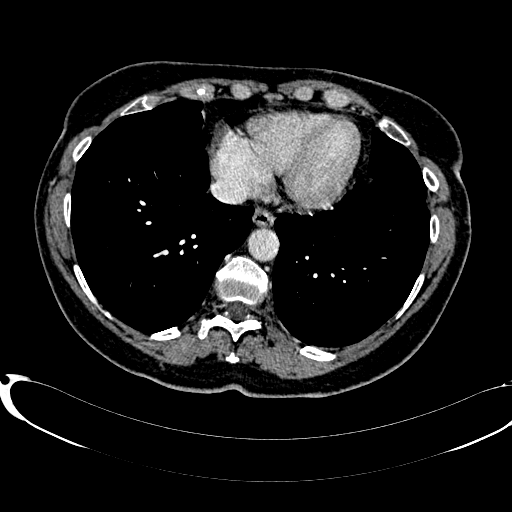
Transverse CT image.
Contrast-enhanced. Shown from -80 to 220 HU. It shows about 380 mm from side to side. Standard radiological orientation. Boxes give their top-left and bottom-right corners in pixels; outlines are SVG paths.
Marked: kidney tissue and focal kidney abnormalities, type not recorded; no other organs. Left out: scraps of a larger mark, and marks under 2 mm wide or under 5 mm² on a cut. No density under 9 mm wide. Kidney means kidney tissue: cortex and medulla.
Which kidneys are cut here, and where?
This slice is roughly 9 cm above the level of the kidneys and shows no kidney.
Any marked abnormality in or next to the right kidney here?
No.
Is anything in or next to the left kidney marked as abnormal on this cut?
No.